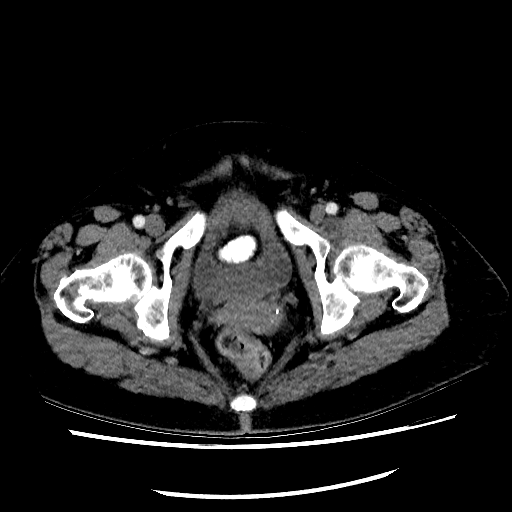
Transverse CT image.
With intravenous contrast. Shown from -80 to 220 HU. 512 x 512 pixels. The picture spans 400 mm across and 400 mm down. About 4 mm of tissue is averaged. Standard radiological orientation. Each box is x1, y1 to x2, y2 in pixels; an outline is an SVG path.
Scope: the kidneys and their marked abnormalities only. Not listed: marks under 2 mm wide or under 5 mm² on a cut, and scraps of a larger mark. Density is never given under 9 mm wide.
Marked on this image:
No kidney is on this slice, which lies about 15 cm below the level of the kidneys.